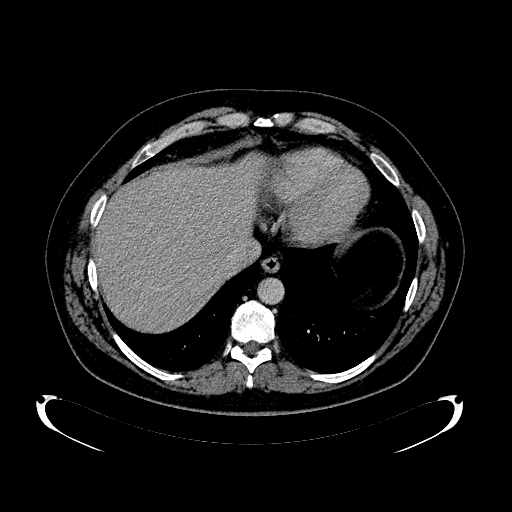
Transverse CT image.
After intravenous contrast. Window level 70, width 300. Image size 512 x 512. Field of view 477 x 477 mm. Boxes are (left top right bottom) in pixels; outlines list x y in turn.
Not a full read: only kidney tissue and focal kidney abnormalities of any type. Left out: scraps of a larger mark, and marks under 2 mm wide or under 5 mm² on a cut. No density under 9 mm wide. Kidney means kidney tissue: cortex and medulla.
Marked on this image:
This slice is roughly 7 cm above the level of the kidneys and shows no kidney.